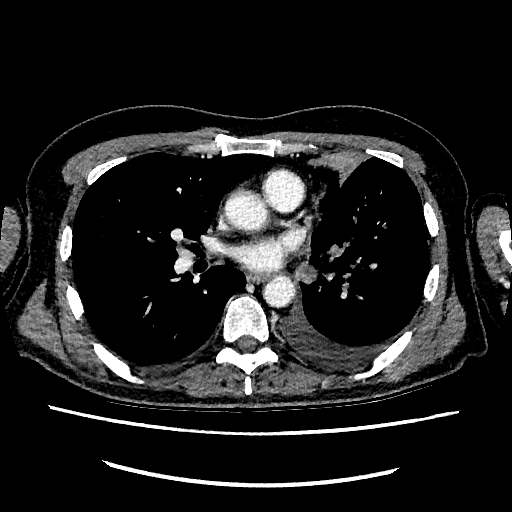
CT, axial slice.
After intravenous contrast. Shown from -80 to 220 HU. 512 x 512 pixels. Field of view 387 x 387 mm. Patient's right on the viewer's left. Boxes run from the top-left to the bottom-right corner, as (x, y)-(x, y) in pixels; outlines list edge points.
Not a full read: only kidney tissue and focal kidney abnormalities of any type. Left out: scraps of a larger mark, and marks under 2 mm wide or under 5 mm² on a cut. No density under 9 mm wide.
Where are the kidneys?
The slice lies above the level of the kidney, by about 14 cm; no kidney tissue is cut.
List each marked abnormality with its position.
None.